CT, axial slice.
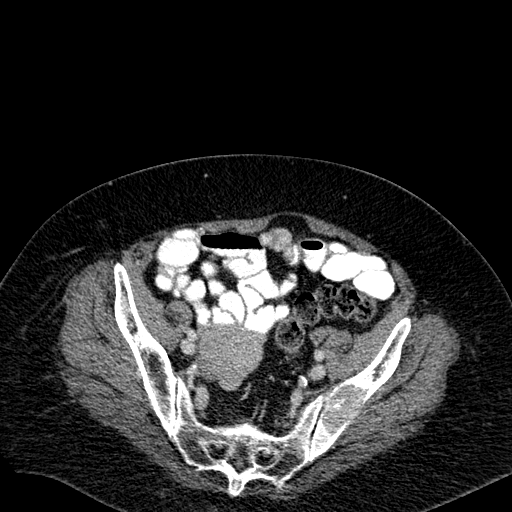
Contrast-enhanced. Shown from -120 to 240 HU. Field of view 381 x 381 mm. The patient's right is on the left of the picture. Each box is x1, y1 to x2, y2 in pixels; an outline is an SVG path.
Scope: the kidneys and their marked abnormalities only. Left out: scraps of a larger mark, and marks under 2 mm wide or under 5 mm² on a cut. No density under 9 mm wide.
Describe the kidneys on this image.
This slice is roughly 9 cm below the level of the kidneys and shows no kidney.